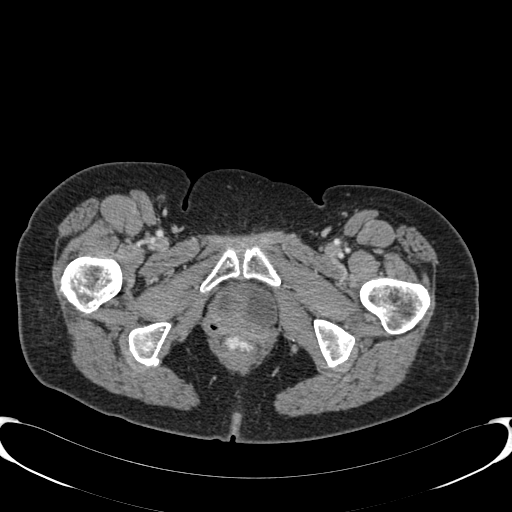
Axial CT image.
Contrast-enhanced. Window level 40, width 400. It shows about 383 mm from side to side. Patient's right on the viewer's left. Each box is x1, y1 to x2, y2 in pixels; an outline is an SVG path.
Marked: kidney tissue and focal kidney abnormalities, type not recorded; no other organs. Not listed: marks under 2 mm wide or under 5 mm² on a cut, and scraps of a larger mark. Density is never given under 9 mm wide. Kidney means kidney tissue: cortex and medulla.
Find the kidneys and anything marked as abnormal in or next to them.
The slice lies below the level of the kidneys, by roughly 19 cm; no kidney tissue is cut.